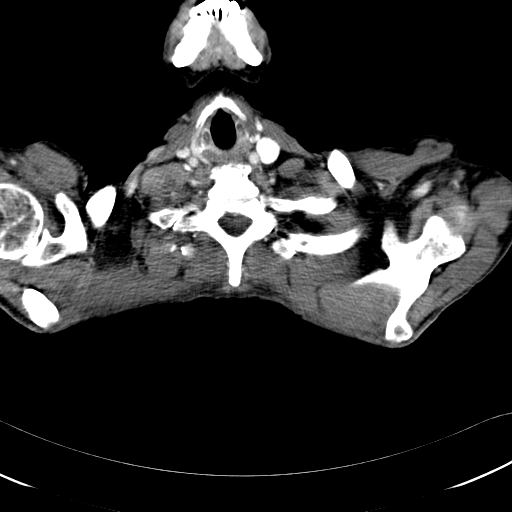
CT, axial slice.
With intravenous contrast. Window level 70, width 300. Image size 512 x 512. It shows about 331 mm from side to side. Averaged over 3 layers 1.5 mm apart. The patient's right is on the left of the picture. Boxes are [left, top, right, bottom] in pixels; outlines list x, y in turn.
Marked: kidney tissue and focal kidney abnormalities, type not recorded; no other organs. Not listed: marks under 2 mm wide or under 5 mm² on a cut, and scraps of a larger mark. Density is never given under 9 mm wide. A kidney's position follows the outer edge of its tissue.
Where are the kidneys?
No kidney is on this slice, which lies about 24 cm above the level of the kidneys.
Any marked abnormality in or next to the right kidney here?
No.
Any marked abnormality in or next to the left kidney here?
No.